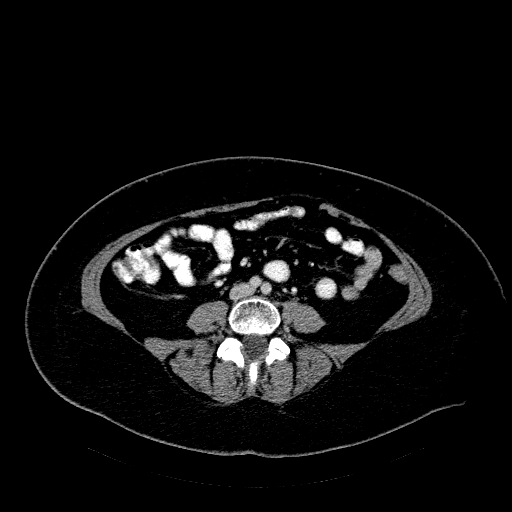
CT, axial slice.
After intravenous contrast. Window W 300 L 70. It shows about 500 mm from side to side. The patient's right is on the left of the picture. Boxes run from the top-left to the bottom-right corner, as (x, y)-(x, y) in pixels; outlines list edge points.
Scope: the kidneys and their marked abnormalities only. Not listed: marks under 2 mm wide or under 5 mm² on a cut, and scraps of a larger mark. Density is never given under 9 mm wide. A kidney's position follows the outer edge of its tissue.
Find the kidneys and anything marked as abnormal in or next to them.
The slice lies below the level of the kidneys, by about 4 cm; no kidney tissue is cut.